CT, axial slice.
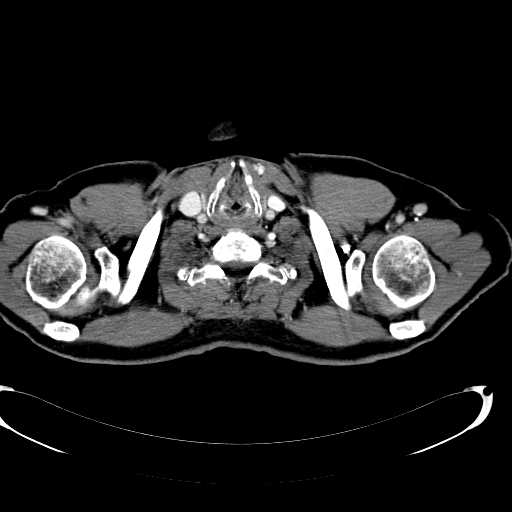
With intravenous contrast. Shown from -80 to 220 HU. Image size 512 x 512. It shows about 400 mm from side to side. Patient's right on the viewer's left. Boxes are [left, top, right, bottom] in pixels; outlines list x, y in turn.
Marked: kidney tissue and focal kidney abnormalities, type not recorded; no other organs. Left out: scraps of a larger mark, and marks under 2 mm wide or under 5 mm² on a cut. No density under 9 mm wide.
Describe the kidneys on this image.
No kidney is on this slice, which lies roughly 31 cm above the level of the kidney.